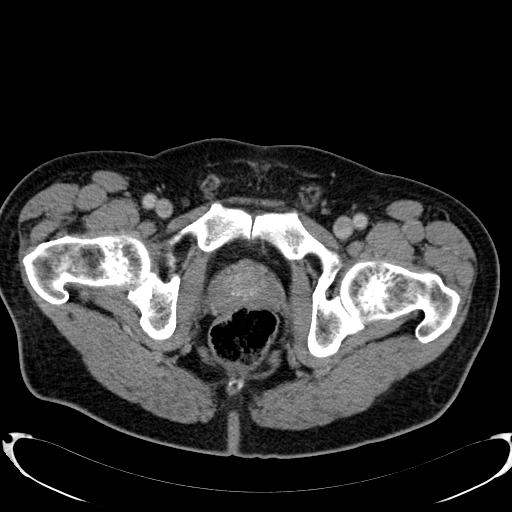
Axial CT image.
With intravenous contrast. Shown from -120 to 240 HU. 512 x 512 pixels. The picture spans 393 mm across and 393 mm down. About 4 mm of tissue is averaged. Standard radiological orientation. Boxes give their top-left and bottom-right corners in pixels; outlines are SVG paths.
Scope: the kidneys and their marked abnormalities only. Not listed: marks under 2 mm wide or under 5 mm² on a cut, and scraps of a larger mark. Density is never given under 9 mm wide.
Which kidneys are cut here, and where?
This slice is roughly 19 cm below the level of the kidneys and shows no kidney.
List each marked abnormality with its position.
None.